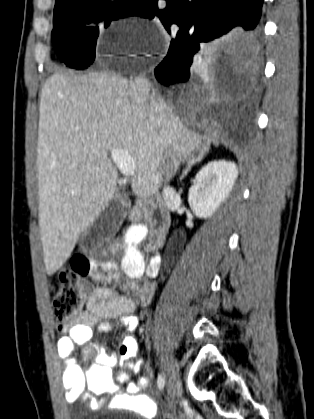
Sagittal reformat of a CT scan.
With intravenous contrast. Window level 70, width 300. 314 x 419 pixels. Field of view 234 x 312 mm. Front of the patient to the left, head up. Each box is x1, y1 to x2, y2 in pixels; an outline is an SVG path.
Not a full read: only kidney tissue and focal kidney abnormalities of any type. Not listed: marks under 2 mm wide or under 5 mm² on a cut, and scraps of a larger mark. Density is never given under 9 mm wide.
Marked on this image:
Right kidney tissue: x1=187 y1=157 x2=239 y2=218.
No focal abnormality is recorded in the right kidney on this cut.